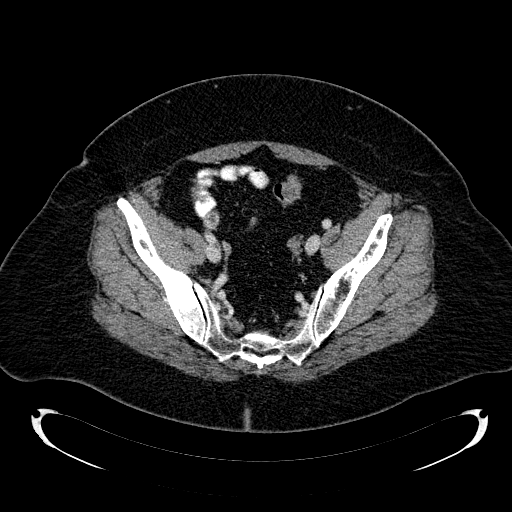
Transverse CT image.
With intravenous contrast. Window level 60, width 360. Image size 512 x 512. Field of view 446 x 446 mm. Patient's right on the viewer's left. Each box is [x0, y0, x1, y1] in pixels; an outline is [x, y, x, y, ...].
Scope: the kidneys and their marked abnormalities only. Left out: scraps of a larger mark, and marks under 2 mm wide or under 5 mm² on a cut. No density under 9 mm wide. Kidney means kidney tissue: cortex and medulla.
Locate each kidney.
This slice is roughly 9 cm below the level of the kidneys and shows no kidney.
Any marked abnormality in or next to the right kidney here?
No.
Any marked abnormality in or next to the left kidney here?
No.